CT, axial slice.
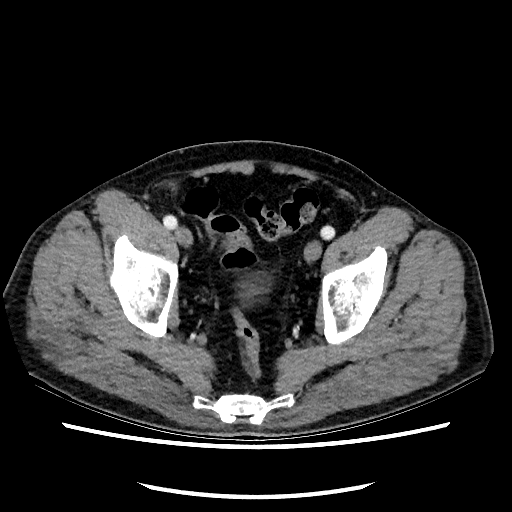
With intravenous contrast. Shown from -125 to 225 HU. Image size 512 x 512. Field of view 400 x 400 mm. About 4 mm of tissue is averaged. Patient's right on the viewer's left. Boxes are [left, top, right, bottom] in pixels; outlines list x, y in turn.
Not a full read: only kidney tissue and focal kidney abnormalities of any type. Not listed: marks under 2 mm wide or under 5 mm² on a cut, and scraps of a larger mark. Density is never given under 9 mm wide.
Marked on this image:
The slice lies below the level of the kidneys, by about 15 cm; no kidney tissue is cut.